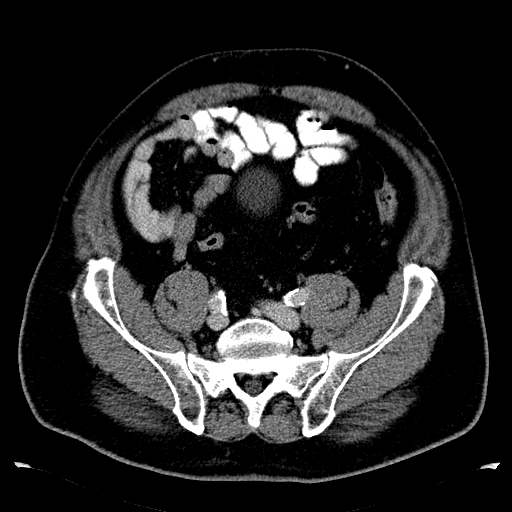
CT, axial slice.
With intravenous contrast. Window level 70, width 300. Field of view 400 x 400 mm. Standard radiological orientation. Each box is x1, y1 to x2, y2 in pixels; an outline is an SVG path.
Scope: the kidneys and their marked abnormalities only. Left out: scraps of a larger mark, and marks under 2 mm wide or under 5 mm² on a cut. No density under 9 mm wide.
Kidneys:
This slice is about 8 cm below the level of the kidneys and shows no kidney.